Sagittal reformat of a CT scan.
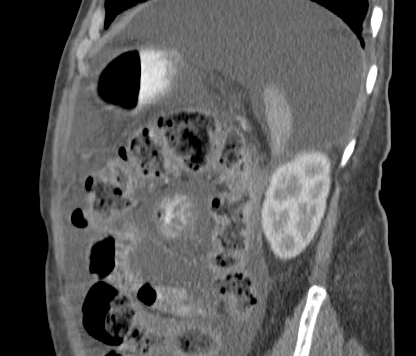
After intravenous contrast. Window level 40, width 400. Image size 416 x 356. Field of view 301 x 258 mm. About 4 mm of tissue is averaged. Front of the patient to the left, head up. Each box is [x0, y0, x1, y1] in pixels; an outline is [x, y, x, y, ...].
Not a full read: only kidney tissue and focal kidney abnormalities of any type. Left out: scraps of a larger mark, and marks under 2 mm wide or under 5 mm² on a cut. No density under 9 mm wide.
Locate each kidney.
Left kidney tissue: [260, 153, 333, 261].
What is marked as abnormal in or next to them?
No focal abnormality is recorded in the left kidney on this cut.